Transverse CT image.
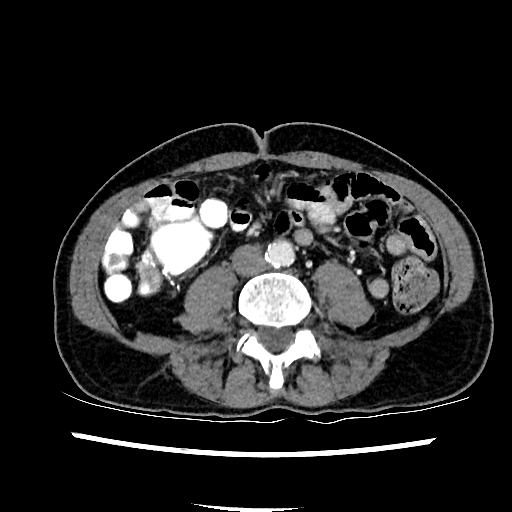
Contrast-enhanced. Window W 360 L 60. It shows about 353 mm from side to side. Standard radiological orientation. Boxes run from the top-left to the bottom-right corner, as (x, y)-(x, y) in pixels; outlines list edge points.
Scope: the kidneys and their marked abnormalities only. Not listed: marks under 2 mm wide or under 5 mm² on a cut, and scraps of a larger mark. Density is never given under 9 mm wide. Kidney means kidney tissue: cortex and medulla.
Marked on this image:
No kidney is on this slice, which lies roughly 3 cm below the level of the kidneys.